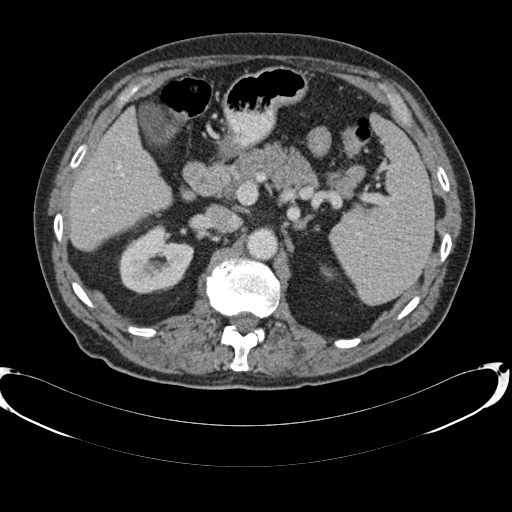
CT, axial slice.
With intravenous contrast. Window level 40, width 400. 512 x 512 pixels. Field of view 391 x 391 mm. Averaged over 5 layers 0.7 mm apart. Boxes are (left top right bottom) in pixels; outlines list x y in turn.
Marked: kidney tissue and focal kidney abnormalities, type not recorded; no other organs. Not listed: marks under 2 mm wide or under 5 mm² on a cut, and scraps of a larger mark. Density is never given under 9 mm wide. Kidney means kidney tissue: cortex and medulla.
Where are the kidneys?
The right renal parenchyma is at (118 225 194 295). The left renal parenchyma is at (320 266 335 280).
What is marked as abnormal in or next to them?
No focal lesion is recorded in either kidney on this cut.